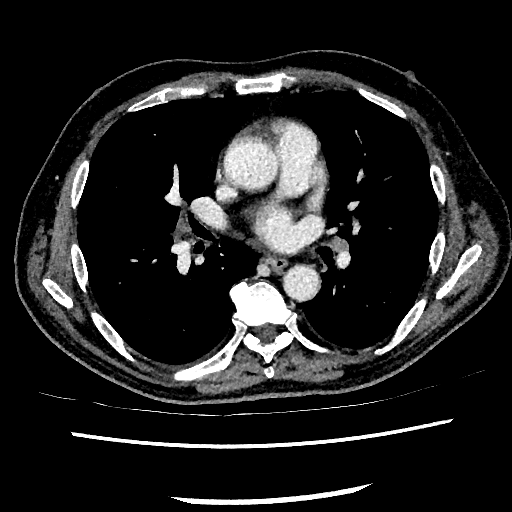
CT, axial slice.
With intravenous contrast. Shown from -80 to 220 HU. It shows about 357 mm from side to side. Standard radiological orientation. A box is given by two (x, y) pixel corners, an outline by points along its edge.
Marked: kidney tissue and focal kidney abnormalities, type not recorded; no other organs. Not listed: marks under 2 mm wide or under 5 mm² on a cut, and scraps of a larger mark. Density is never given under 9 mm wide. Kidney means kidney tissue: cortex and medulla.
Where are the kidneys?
This slice is roughly 12 cm above the level of the kidneys and shows no kidney.
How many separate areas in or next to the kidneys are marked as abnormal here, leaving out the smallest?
None.